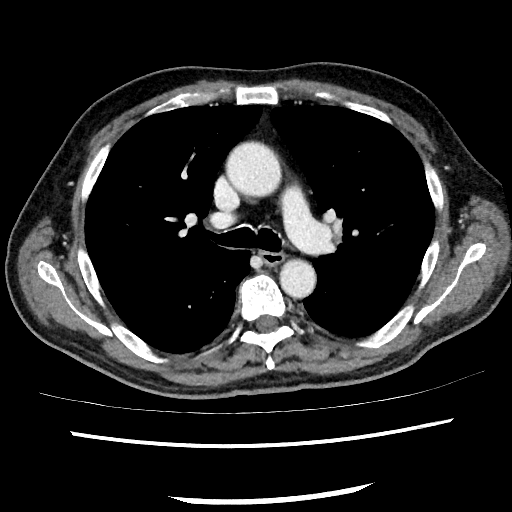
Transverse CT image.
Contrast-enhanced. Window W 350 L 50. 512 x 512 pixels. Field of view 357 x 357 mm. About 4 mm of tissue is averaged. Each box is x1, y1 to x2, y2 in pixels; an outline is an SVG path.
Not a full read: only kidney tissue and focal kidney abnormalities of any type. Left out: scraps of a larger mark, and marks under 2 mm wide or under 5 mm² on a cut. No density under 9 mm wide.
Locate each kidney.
The slice lies above the level of the kidneys, by about 16 cm; no kidney tissue is cut.
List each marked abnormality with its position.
None.